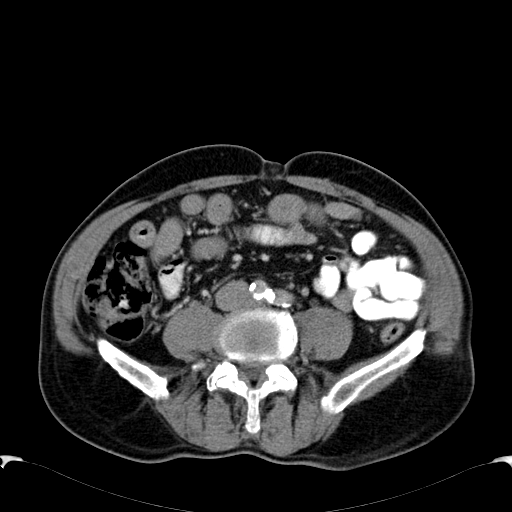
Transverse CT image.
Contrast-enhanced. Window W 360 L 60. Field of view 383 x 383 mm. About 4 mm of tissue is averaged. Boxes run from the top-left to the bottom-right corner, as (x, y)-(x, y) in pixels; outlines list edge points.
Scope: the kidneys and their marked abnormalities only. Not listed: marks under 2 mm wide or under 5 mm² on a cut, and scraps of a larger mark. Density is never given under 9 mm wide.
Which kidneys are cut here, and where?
No kidney is on this slice, which lies about 3 cm below the level of the kidneys.
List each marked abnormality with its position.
None.